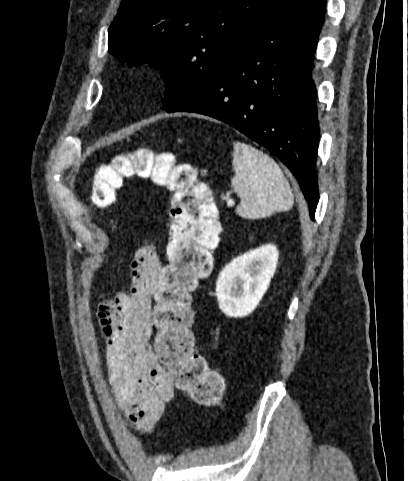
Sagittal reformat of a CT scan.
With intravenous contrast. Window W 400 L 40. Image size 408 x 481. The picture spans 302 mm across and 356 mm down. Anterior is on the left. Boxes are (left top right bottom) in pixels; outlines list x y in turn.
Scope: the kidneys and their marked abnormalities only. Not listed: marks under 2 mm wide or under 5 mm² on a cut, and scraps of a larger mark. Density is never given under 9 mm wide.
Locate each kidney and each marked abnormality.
Left kidney tissue: (214 243 279 320).
No focal abnormality is recorded in the left kidney on this cut.